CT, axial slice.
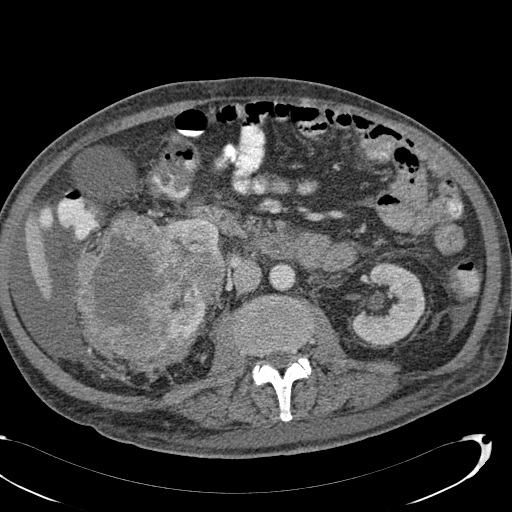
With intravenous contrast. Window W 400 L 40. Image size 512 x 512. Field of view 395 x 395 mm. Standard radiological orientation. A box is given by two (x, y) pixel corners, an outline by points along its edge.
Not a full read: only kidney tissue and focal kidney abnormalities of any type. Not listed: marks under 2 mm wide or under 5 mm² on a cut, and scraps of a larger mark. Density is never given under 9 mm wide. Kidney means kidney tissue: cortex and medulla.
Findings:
Right kidney tissue: in two parts, outline (185, 219) (202, 219) (210, 222) (215, 226) (219, 234) (218, 244) (221, 250) (223, 263) (211, 251) (202, 245) (199, 239) (181, 239) (174, 236) (170, 232) (164, 231) (159, 227) (166, 226) (170, 223) (182, 221) and outline (201, 304) (205, 304) (208, 306) (211, 305) (211, 309) (201, 329) (196, 328) (190, 336) (183, 336) (181, 333) (182, 326) (199, 305). Left kidney tissue: (351, 262)-(427, 348).
| Finding and side | Description | Size on this cut | Attenuation | Position |
|---|---|---|---|---|
| lesion, right kidney | - | 122 x 116 mm | mean about 45 HU, lower than the kidney tissue beside it (about 95 HU) | outline (123, 215) (133, 215) (145, 218) (159, 228) (171, 232) (175, 236) (182, 239) (200, 239) (202, 244) (212, 251) (221, 262) (222, 279) (213, 304) (207, 306) (204, 304) (200, 305) (182, 327) (181, 330) (181, 332) (184, 336) (189, 336) (195, 328) (199, 328) (196, 342) (183, 359) (174, 364) (164, 366) (155, 371) (131, 370) (116, 363) (113, 363) (100, 356) (85, 339) (85, 330) (82, 326) (80, 315) (76, 309) (76, 276) (79, 257) (81, 253) (94, 249) (101, 235) (111, 226) (116, 218) |
No focal abnormality is marked in the left kidney on this image.